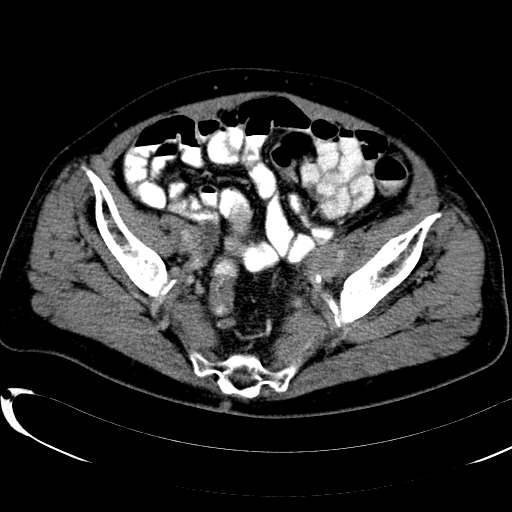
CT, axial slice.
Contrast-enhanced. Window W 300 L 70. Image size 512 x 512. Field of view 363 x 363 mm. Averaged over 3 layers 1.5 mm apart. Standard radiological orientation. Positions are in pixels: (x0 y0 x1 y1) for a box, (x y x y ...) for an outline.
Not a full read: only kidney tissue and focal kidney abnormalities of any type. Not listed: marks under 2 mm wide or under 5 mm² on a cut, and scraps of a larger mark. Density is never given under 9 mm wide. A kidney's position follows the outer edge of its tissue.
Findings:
No kidney is on this slice, which lies roughly 7 cm below the level of the kidneys.